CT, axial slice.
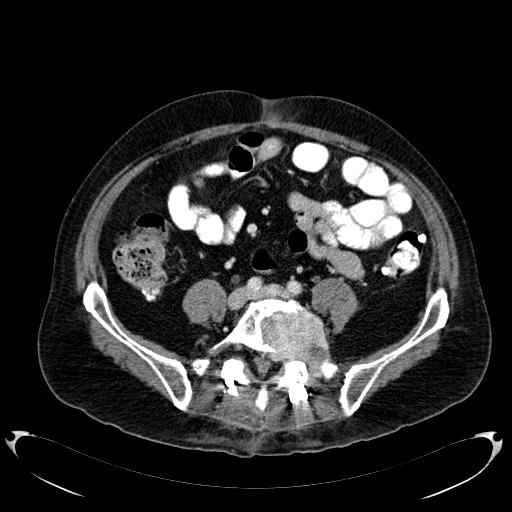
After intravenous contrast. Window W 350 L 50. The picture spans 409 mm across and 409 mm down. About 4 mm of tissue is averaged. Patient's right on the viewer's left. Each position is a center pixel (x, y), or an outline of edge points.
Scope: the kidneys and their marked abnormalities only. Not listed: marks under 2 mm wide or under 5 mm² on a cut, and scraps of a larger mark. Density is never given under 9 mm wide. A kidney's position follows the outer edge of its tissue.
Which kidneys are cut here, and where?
This slice is about 5 cm below the level of the kidneys and shows no kidney.
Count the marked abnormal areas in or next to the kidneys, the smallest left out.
None.